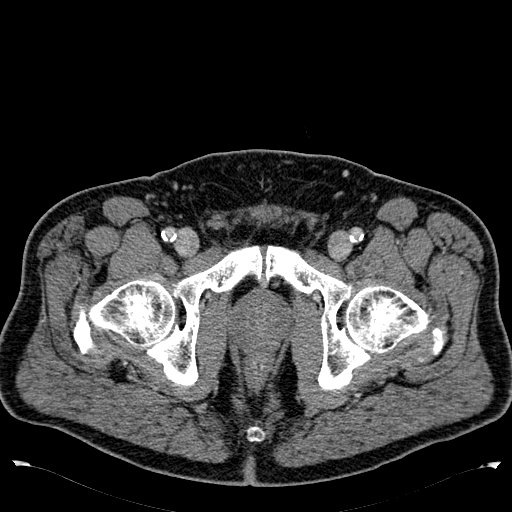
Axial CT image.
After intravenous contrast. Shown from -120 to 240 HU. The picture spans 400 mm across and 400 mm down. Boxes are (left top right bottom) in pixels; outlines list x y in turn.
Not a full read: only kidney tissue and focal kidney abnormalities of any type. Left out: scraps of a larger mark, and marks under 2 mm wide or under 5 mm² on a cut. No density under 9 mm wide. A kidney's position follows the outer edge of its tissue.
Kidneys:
No kidney is on this slice, which lies about 19 cm below the level of the kidneys.